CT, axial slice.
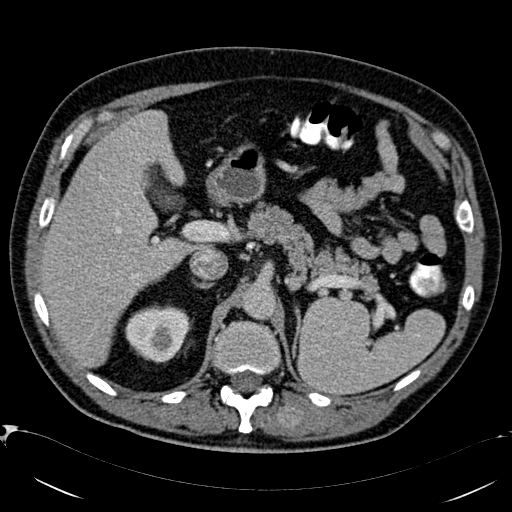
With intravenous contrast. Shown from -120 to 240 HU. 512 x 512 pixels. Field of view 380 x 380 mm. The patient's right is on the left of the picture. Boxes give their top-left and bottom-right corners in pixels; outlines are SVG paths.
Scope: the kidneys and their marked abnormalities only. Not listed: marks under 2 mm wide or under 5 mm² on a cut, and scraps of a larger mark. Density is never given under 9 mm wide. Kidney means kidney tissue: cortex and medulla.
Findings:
Right kidney tissue: x1=125 y1=304 x2=192 y2=364, at the level of its upper pole. The left kidney is not seen on this cut.
No focal abnormality is marked in the right kidney on this image.